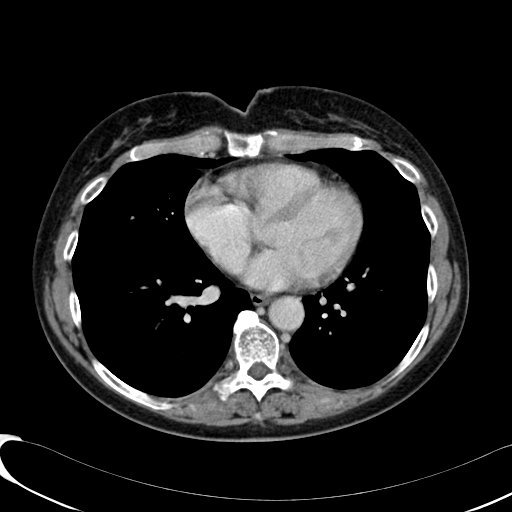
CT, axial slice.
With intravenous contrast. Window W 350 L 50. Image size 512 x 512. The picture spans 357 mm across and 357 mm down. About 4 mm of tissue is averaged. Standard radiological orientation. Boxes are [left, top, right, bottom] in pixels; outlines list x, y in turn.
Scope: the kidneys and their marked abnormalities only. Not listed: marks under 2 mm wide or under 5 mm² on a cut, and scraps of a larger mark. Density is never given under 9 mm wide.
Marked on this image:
This slice is about 9 cm above the level of the kidneys and shows no kidney.